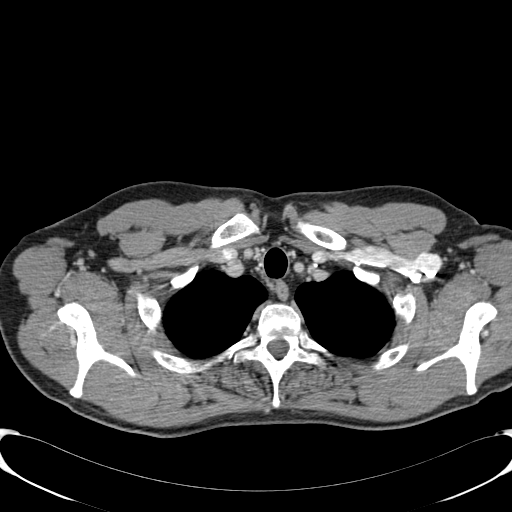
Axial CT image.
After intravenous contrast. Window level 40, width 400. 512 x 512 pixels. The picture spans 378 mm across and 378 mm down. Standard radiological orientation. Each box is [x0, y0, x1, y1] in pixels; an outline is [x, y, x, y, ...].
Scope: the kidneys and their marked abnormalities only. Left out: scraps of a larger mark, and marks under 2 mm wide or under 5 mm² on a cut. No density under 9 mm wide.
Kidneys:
The slice lies above the level of the kidney, by about 27 cm; no kidney tissue is cut.